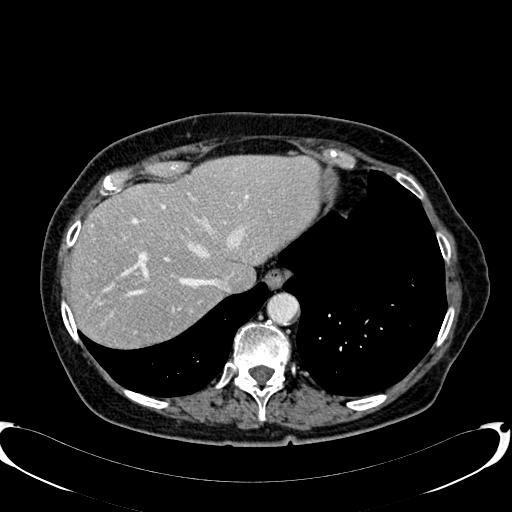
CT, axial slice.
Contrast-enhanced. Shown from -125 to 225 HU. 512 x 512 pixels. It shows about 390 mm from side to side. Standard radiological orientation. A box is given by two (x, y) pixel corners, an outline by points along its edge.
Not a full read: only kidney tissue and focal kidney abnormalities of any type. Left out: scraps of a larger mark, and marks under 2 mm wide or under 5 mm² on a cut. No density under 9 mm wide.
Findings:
The slice lies above the level of the kidney, by roughly 4 cm; no kidney tissue is cut.